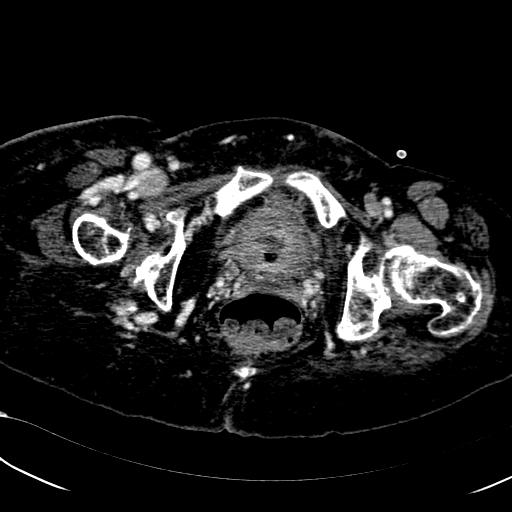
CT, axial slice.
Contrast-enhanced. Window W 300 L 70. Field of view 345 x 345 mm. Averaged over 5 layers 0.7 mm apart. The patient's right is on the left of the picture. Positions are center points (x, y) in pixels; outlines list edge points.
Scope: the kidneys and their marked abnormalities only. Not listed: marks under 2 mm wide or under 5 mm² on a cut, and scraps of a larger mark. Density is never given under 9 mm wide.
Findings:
No kidney is on this slice, which lies roughly 20 cm below the level of the kidney.